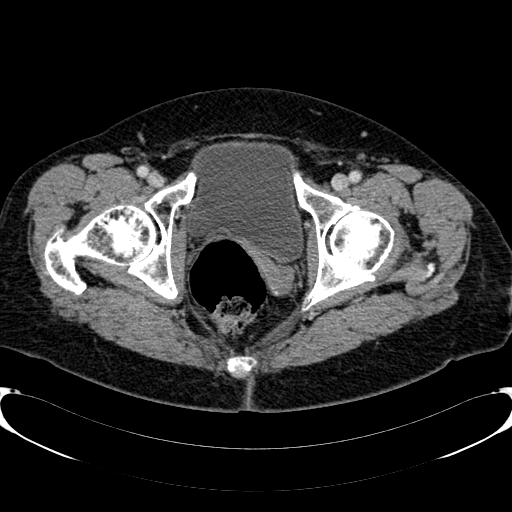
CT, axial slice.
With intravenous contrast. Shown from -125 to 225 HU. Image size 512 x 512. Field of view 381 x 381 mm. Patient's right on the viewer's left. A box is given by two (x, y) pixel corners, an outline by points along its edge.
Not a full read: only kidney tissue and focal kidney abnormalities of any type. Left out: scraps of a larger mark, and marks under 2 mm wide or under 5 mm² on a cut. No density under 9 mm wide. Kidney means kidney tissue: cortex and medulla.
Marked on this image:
No kidney is on this slice, which lies roughly 14 cm below the level of the kidneys.